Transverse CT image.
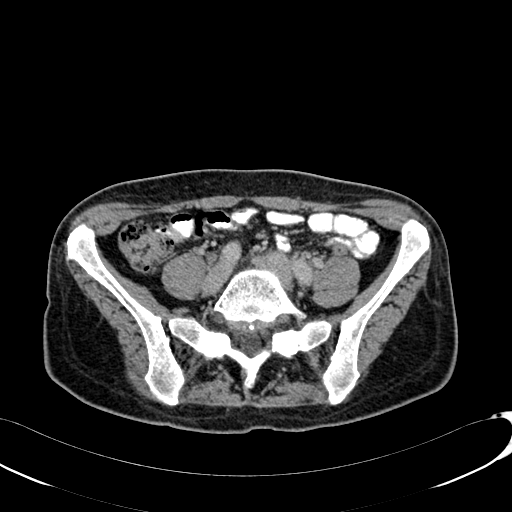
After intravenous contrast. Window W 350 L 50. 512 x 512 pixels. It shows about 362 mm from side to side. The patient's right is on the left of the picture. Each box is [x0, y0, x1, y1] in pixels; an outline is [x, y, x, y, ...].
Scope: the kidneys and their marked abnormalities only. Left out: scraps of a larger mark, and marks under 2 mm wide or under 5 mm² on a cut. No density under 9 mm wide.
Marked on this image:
No kidney is on this slice, which lies about 7 cm below the level of the kidneys.